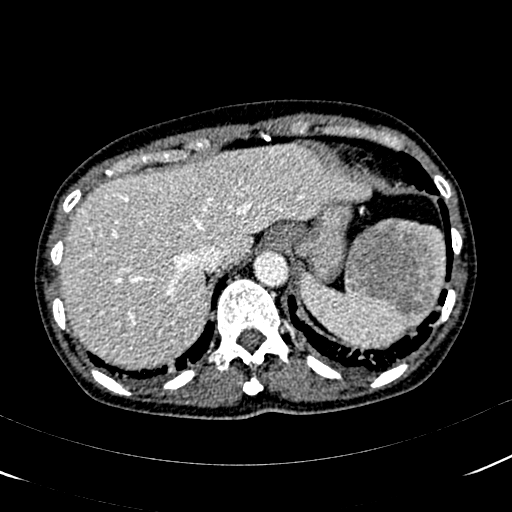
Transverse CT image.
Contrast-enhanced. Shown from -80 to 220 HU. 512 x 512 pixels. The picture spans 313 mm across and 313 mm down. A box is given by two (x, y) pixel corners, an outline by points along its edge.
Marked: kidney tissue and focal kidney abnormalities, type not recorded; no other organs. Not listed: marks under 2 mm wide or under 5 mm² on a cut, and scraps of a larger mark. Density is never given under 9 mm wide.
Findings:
This slice is less than 3 cm above the level of the kidneys and shows no kidney.